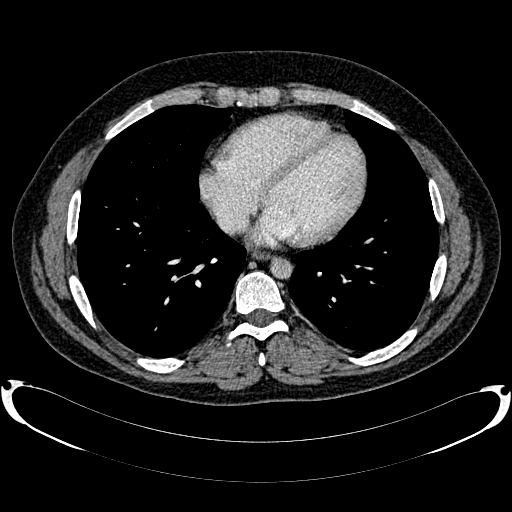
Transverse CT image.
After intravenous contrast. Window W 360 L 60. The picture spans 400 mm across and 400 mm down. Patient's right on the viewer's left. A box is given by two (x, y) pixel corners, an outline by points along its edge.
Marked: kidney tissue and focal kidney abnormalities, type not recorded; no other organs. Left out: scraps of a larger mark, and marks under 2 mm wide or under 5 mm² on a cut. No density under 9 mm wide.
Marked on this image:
This slice is roughly 11 cm above the level of the kidneys and shows no kidney.